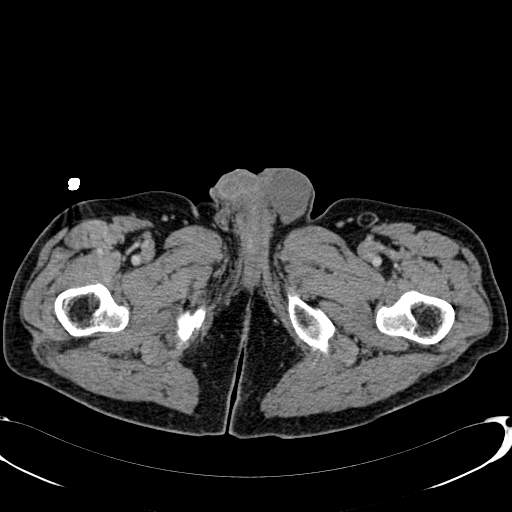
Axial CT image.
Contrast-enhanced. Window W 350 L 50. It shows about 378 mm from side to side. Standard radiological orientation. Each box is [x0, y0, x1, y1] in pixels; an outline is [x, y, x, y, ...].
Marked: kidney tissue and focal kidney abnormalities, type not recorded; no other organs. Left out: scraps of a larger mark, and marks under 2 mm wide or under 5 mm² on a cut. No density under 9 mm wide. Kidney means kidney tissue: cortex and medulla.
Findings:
The slice lies below the level of the kidneys, by about 21 cm; no kidney tissue is cut.